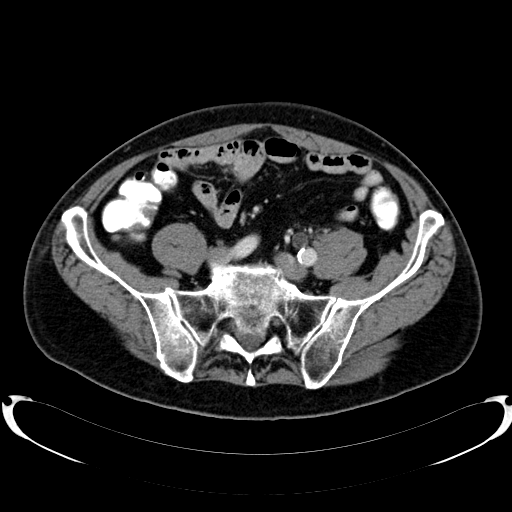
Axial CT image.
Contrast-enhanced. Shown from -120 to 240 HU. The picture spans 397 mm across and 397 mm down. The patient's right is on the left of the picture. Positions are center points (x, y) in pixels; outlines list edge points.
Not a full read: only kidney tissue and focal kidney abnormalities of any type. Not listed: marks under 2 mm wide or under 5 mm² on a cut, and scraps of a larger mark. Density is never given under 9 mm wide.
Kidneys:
This slice is about 6 cm below the level of the kidneys and shows no kidney.